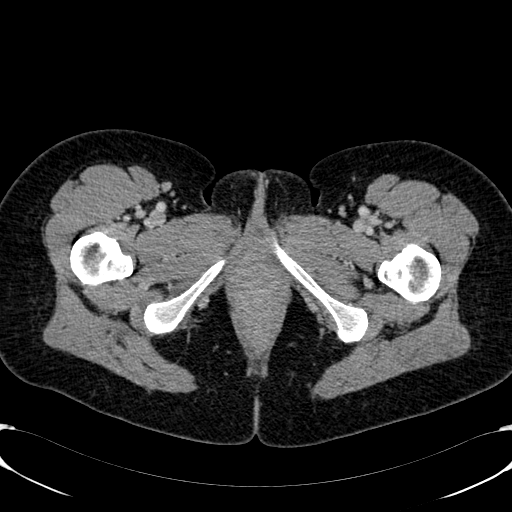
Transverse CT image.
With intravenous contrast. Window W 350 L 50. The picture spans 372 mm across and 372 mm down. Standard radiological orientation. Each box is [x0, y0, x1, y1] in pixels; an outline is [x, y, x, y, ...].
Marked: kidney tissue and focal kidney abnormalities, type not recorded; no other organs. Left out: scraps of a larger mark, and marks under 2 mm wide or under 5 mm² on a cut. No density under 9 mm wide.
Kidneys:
No kidney is on this slice, which lies about 20 cm below the level of the kidneys.